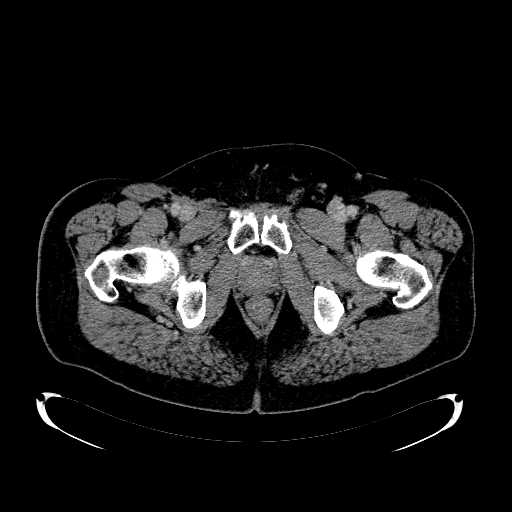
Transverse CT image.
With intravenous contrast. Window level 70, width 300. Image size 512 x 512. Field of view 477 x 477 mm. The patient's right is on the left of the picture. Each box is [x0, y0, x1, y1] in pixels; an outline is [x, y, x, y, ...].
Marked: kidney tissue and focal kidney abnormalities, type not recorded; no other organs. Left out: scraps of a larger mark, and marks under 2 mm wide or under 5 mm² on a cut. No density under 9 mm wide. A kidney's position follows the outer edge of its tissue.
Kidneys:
No kidney is on this slice, which lies about 23 cm below the level of the kidneys.